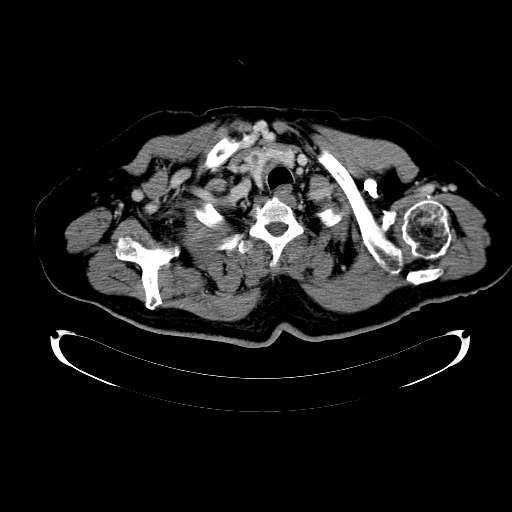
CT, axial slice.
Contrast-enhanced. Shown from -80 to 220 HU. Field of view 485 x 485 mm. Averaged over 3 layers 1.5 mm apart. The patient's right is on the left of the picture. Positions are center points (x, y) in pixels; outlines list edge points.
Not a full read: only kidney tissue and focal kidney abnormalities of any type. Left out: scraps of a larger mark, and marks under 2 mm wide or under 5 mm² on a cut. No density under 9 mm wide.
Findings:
This slice is roughly 26 cm above the level of the kidneys and shows no kidney.